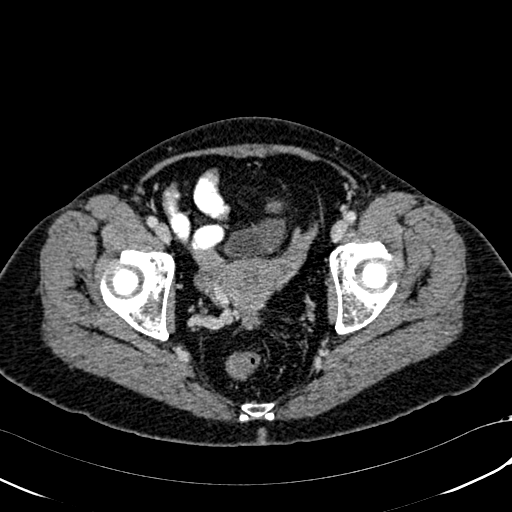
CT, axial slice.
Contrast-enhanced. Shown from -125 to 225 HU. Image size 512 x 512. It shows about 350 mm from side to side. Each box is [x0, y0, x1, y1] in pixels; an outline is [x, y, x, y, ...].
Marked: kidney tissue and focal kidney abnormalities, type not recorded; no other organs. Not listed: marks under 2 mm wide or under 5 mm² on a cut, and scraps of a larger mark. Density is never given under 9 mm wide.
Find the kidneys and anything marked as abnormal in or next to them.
The slice lies below the level of the kidneys, by about 13 cm; no kidney tissue is cut.